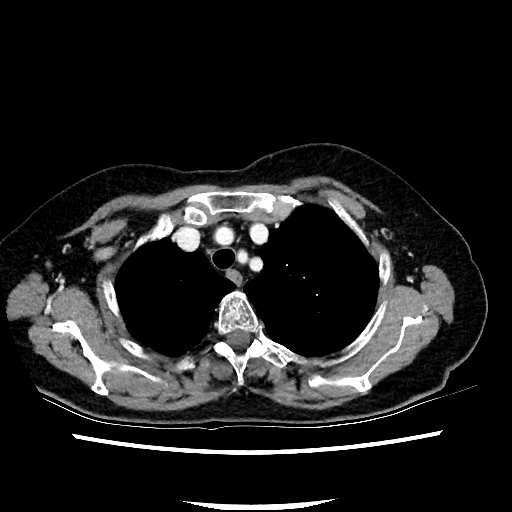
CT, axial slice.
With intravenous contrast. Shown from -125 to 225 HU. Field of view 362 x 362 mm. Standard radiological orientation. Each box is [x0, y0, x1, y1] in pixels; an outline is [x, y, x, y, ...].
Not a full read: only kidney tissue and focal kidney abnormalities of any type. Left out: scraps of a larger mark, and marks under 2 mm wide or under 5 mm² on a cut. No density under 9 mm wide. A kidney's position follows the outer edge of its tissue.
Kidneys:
The slice lies above the level of the kidneys, by about 23 cm; no kidney tissue is cut.